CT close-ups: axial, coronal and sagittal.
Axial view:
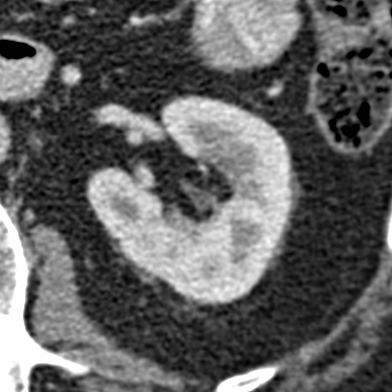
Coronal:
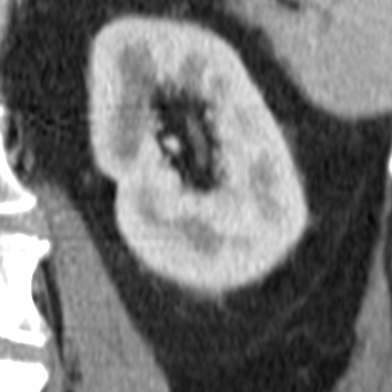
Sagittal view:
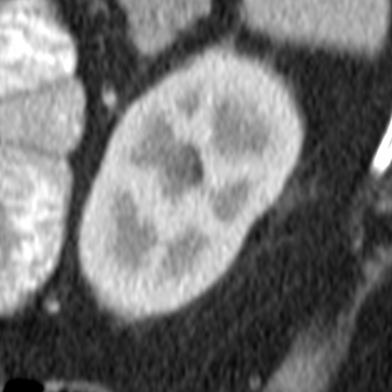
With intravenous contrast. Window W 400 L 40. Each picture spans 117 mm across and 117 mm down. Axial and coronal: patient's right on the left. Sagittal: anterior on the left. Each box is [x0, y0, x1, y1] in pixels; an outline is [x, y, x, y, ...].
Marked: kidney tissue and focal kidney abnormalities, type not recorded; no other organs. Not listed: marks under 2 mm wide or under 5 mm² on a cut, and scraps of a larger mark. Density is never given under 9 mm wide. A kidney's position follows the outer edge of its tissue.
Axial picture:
The left renal parenchyma is at [84, 94, 296, 307], at the level of its middle third.
The left kidney shows no marked abnormality here.
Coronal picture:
Left kidney [85, 11, 311, 297].
No abnormality is recorded in the left kidney on this cut.
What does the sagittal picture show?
Left kidney [76, 45, 306, 321].
No abnormality is recorded in the left kidney on this cut.